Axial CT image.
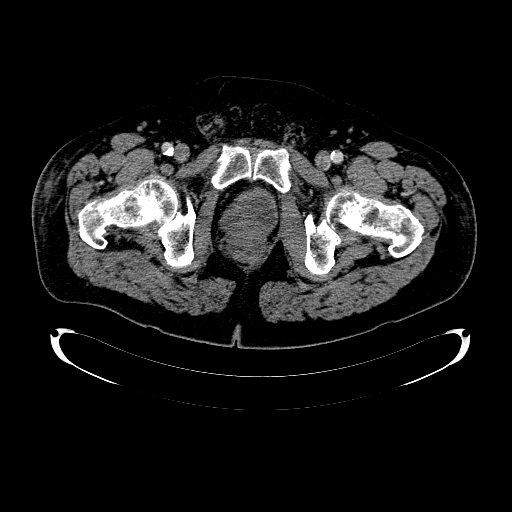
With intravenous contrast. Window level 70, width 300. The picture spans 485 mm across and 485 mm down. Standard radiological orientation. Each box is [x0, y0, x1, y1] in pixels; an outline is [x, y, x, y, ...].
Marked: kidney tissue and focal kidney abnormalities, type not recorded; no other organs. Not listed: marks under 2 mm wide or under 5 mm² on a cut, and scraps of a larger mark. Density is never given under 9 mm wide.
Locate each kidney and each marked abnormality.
No kidney is on this slice, which lies roughly 18 cm below the level of the kidneys.